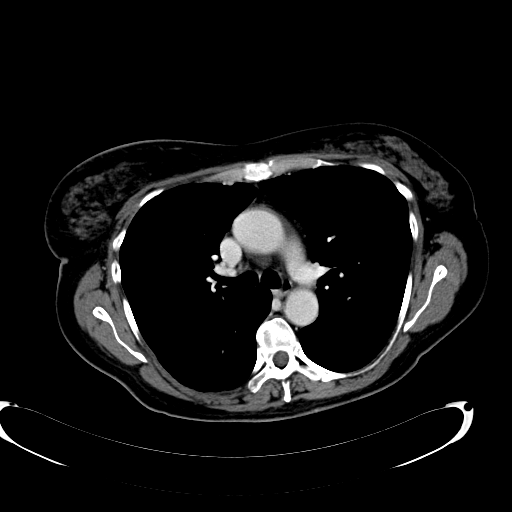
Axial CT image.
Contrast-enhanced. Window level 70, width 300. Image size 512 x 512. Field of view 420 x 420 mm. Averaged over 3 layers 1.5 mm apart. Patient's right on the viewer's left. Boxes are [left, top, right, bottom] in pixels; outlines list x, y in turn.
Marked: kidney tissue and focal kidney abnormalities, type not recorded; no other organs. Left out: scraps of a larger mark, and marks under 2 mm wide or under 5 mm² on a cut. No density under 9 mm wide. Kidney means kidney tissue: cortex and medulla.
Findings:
The slice lies above the level of the kidneys, by roughly 16 cm; no kidney tissue is cut.